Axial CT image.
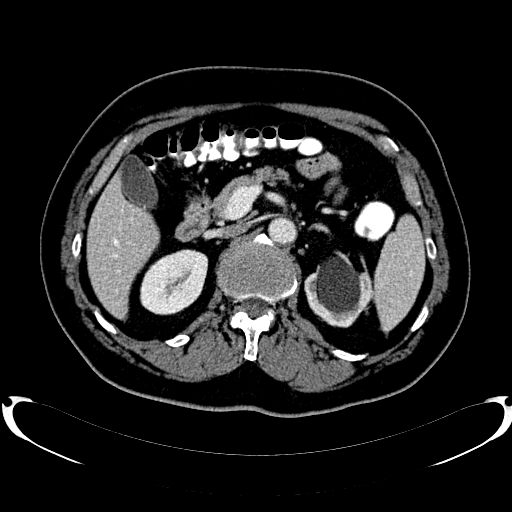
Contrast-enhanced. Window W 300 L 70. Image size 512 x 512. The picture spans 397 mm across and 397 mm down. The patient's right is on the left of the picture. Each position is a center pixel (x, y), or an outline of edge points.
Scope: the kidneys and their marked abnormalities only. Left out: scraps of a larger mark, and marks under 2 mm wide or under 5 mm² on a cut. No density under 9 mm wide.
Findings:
Right kidney tissue: outline (183, 250) (194, 250) (202, 254) (206, 254) (206, 257) (209, 260) (201, 294) (194, 301) (195, 302) (178, 312) (172, 314) (155, 314) (155, 312) (148, 310) (146, 306) (142, 304) (144, 304) (144, 303) (141, 303) (144, 301) (143, 285) (146, 276) (150, 269) (158, 261) (169, 255) (175, 254) (175, 252); the slice crosses its upper third. Left kidney tissue: outline (313, 274) (317, 274) (316, 289) (321, 303) (331, 311) (336, 312) (347, 310) (356, 303) (358, 300) (358, 293) (360, 289) (359, 277) (362, 275) (370, 275) (371, 299) (367, 307) (352, 325) (347, 327) (332, 325) (322, 320) (311, 310) (305, 293) (305, 280) (308, 276).
No focal abnormality is marked in either kidney on this image.